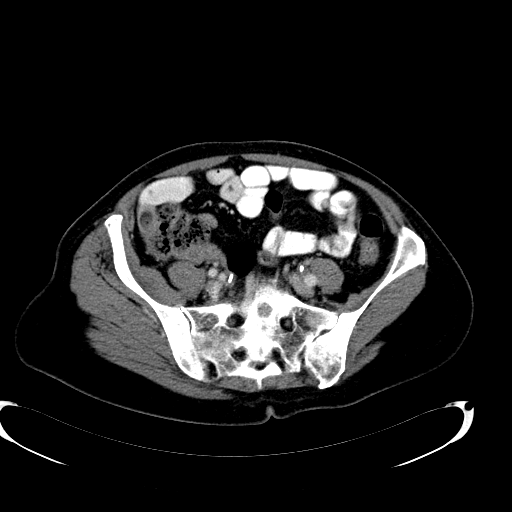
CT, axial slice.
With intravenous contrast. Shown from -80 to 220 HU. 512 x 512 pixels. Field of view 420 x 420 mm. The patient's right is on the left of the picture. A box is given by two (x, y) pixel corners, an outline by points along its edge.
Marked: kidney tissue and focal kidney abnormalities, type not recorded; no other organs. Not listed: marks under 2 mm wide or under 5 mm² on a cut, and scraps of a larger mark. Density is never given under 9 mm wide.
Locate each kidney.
This slice is roughly 9 cm below the level of the kidneys and shows no kidney.
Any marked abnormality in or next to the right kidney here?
No.
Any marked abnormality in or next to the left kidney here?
No.